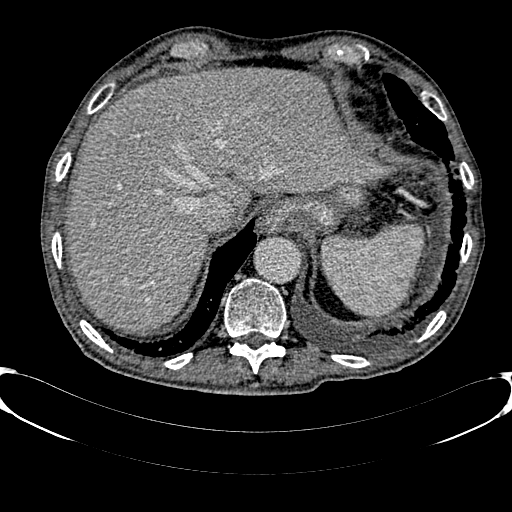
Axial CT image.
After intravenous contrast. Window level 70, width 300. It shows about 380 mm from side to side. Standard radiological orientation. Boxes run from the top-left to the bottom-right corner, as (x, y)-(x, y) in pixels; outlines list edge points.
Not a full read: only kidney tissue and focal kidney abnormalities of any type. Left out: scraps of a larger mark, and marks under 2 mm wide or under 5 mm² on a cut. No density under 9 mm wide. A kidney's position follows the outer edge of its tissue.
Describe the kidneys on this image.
This slice is less than 3 cm above the level of the kidneys and shows no kidney.